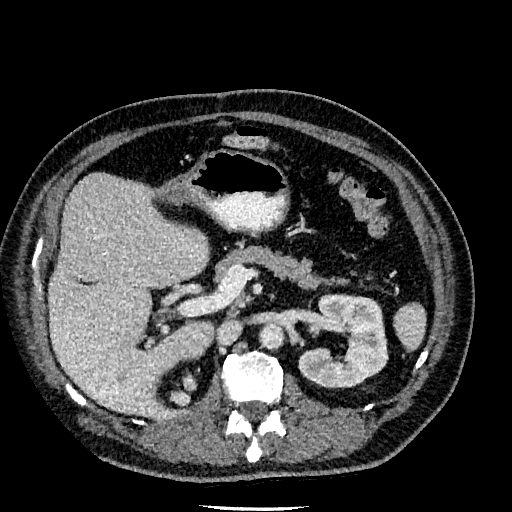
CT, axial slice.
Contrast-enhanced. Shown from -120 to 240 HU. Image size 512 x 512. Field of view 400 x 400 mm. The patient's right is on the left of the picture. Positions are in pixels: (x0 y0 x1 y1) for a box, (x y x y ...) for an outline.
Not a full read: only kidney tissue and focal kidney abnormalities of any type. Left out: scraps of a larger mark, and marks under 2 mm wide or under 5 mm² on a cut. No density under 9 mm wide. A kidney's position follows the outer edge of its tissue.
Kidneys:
There is no right kidney. Left kidney (297 294 389 388), cut through its middle third.
The left kidney shows no marked focal lesion here.